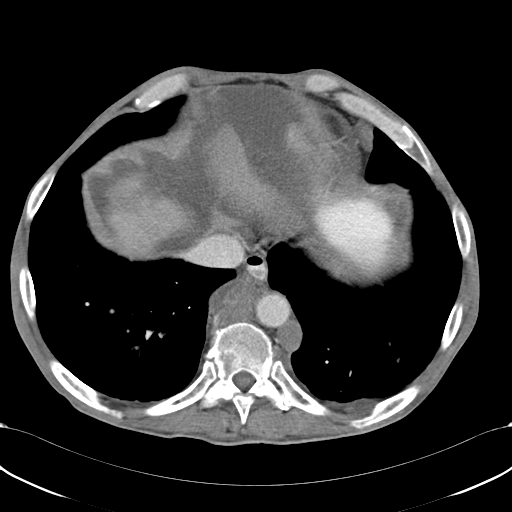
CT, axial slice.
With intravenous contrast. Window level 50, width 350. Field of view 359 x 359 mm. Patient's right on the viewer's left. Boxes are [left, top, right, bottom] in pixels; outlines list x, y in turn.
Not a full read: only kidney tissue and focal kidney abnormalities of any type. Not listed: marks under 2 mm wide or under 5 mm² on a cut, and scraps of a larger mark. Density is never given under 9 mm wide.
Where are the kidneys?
The slice lies above the level of the kidney, by about 9 cm; no kidney tissue is cut.
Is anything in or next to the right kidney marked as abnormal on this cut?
No.
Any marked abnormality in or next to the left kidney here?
No.